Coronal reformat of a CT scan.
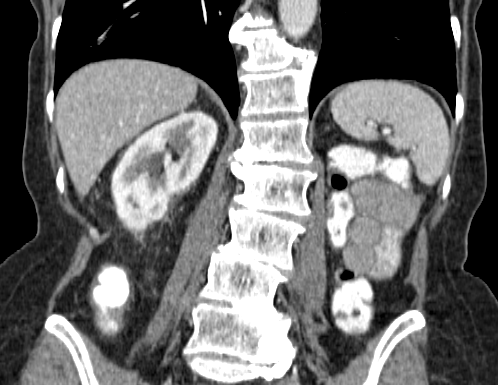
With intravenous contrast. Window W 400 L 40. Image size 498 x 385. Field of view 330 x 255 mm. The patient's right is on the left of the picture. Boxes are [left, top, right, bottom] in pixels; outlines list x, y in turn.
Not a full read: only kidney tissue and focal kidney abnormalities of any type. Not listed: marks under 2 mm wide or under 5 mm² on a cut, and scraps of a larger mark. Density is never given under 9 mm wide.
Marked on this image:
The right renal parenchyma is at [110, 109, 219, 233]. The left kidney is not seen on this cut.